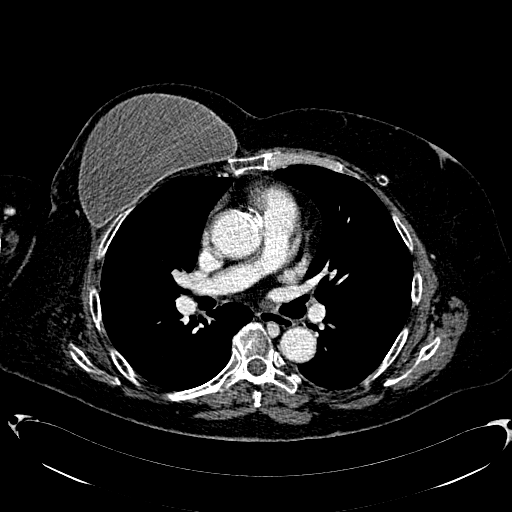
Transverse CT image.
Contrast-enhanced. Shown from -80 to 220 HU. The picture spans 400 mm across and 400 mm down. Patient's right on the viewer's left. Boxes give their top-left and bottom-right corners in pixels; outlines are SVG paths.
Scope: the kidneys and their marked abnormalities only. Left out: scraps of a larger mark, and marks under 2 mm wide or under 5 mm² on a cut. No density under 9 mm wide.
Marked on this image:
This slice is roughly 14 cm above the level of the kidneys and shows no kidney.